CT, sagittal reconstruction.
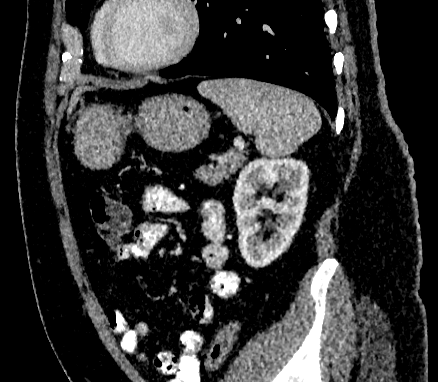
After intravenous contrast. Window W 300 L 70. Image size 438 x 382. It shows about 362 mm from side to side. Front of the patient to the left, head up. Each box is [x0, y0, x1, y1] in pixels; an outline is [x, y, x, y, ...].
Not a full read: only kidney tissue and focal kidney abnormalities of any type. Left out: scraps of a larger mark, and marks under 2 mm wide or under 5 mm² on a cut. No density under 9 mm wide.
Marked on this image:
Left kidney tissue: outline [260, 159, 294, 159, 302, 161, 307, 165, 309, 169, 310, 180, 304, 217, 302, 219, 298, 232, 294, 236, 293, 242, 289, 248, 269, 266, 255, 269, 248, 266, 241, 253, 239, 245, 239, 230, 237, 225, 237, 216, 233, 206, 233, 194, 236, 188, 238, 177, 240, 176, 246, 166, 250, 162].
The left kidney shows no marked focal lesion here.